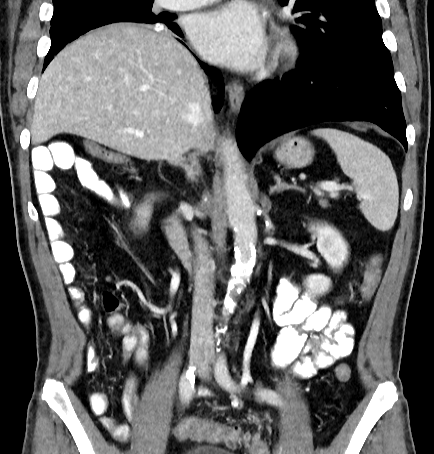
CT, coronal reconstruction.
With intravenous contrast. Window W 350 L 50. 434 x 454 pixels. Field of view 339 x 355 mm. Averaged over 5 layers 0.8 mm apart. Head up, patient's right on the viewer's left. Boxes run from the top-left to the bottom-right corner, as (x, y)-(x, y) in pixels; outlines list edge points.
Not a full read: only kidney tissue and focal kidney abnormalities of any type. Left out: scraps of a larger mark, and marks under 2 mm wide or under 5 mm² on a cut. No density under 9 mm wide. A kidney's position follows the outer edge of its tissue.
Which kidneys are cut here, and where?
The right renal parenchyma is at (131, 194)-(156, 234). Left kidney tissue: in two parts, outline (312, 274) (325, 274) (330, 277) (331, 285) (326, 293) (315, 294) (306, 290) (305, 279) (309, 275) and outline (308, 224) (330, 224) (340, 230) (349, 248) (348, 259) (344, 266) (340, 269) (331, 269) (328, 266) (317, 248) (316, 236) (309, 230) (307, 227).
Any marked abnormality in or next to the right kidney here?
No. No focal abnormality is recorded in the right kidney on this cut.
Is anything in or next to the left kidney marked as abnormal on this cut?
No. The left kidney shows no marked focal abnormality here.